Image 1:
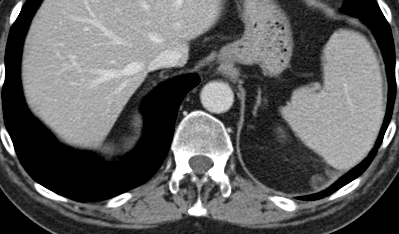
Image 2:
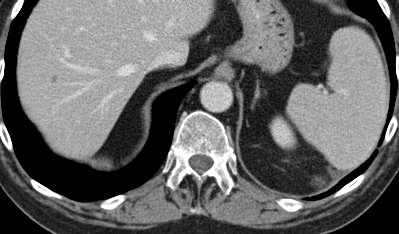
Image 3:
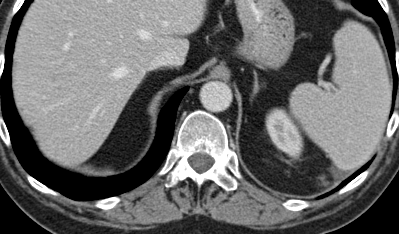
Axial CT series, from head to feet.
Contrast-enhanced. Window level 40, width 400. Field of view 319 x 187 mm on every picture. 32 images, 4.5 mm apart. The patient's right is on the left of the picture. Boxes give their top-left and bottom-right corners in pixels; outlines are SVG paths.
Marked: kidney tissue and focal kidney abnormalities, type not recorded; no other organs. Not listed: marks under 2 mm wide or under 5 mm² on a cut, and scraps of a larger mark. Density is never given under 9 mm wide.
Left kidney: first seen on image 2. On image 3, left kidney x1=263 y1=107 x2=305 y2=162. Images 1 to 3: no lesion recorded.
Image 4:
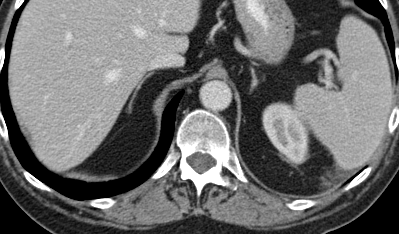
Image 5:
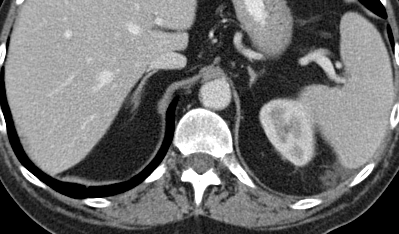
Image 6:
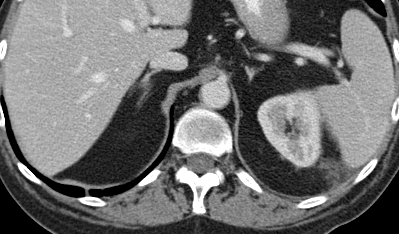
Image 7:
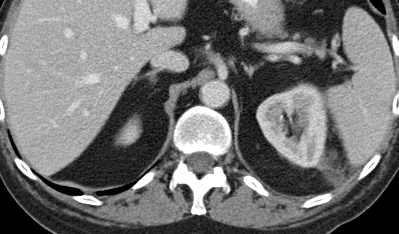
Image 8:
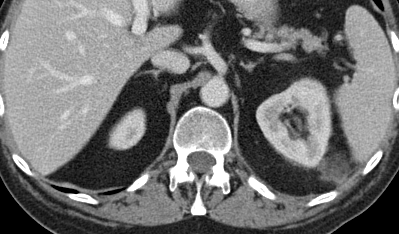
The right kidney comes into view on image 7. Image 5: left kidney x1=257 y1=97 x2=316 y2=169. A lesion on the left continues beyond image 8.
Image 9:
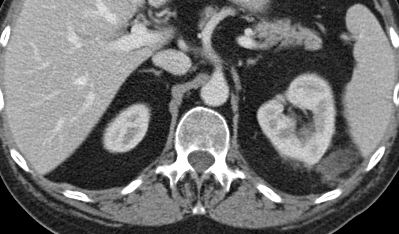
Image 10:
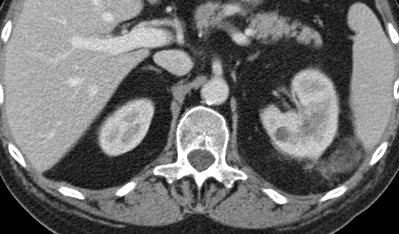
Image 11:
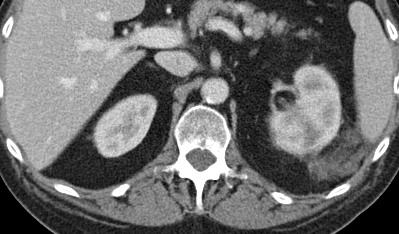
Image 11: right kidney x1=91 y1=92 x2=159 y2=159. 12 x 12 mm lesion of the left kidney, on images 9 to 10, widest on image 10 at x1=273 y1=125 x2=289 y2=141; average density 20 HU, close to water in density, lower than the kidney tissue beside it (about 125 HU). A further lesion on the left goes on past image 11.
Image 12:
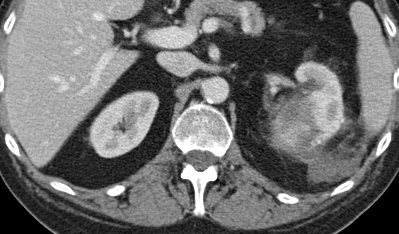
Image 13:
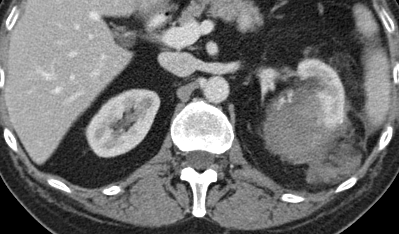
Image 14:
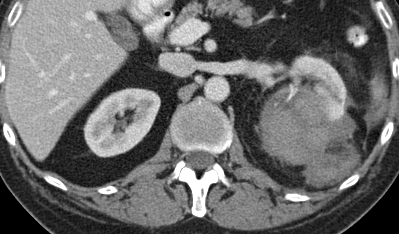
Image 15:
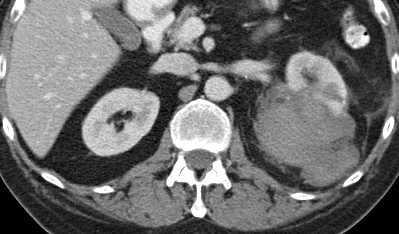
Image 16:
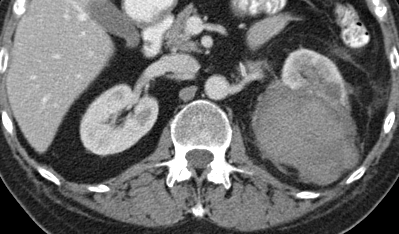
Image 13: right kidney x1=84 y1=87 x2=162 y2=159 and left kidney outline M309 58L326 63L337 73L342 82L344 89V100L345 102L347 100V119L344 120L342 124H339L336 127L325 128L323 126L322 114L318 109L317 94L311 89L305 87H297L299 83L296 78L298 63Z. The left kidney shows a lesion that goes on past image 16.
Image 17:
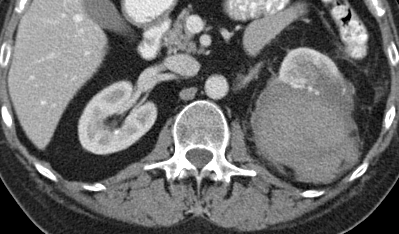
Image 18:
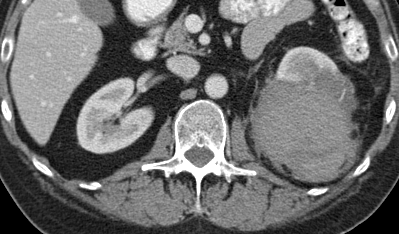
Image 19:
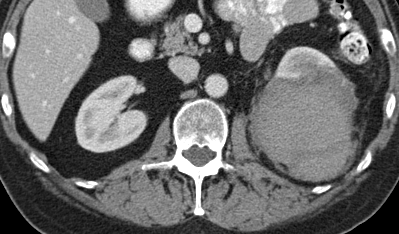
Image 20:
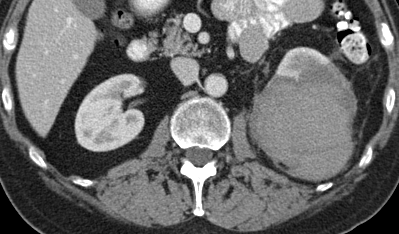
On image 18, right kidney x1=75 y1=76 x2=156 y2=155 and left kidney outline M298 47H308L316 49L317 51L331 58L339 70L330 71L324 68L319 69L317 67H311L305 71L302 79L300 80L293 81L275 79L282 59L289 49Z. The left kidney shows a lesion that goes on past image 20.
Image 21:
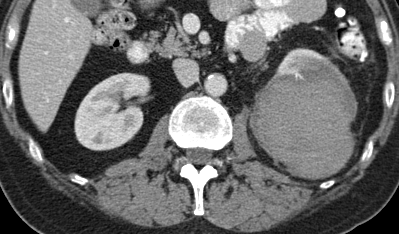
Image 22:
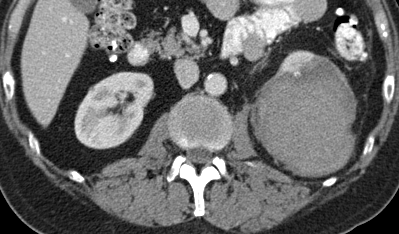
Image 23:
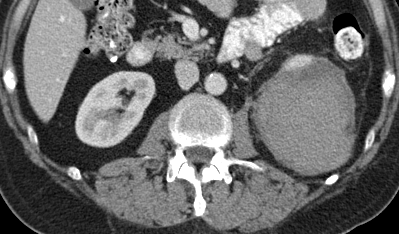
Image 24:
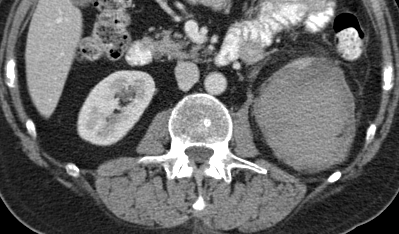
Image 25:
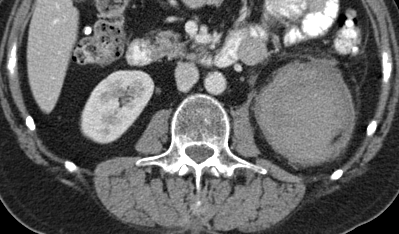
On image 23, right kidney x1=73 y1=70 x2=157 y2=149 and left kidney outline M298 54H308L314 56L315 59L309 65L303 67L280 69L287 60Z. Lesion of the right kidney, anterolateral part, at the junction of the lower pole and interpolar region, 6 x 4 mm, seen on image 22, x1=88 y1=85 x2=96 y2=92. The left kidney shows a lesion that goes on past image 25. The left kidney ends on image 24.
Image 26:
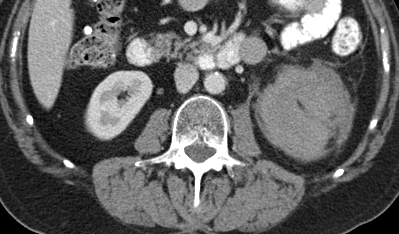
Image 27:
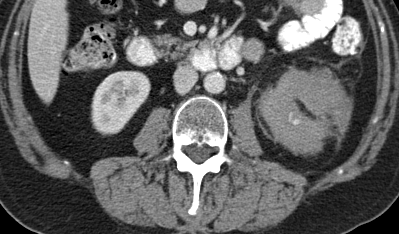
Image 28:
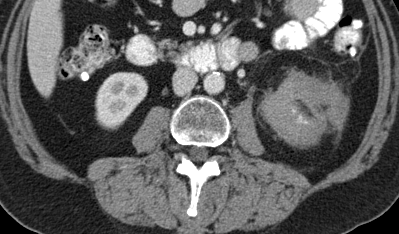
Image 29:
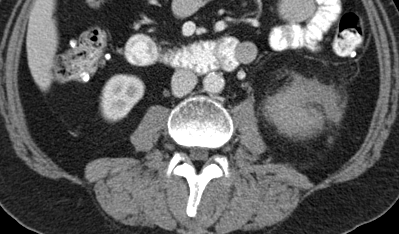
On image 28, right kidney x1=94 y1=71 x2=150 y2=131. The left kidney shows a lesion that goes on past image 29.
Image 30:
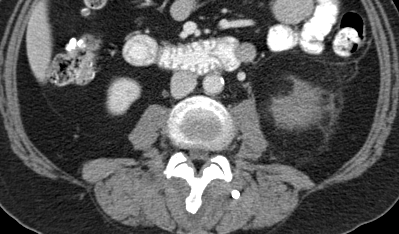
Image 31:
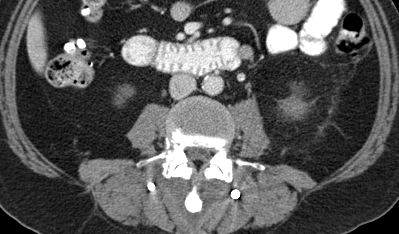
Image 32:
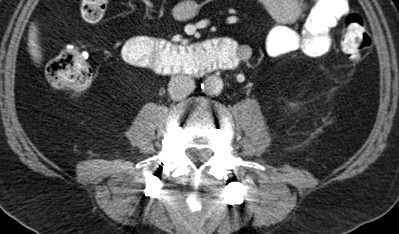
On image 30, right kidney x1=105 y1=76 x2=144 y2=118. The left kidney has a lesion of 96 x 84 mm, on images 6 to 31, widest on image 21 at outline M315 59L327 60L330 63H333L343 74L352 92H354L356 99V114L354 115V118L353 117L351 121V138L353 143V150L346 165L339 172L331 176L320 179H308L295 175L292 173L293 172L291 170H289L292 168L289 166L270 158L271 156L262 146L259 143L258 144L255 138L251 129V115L252 117L254 103L257 95L274 76L277 74H286L300 79L303 76V74L300 72L299 68L303 63Z; mean about 60 HU, lower than the kidney tissue beside it (about 115 HU). The right kidney ends on image 30.
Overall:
Right kidney: about 12 cm long, about 190 mL of kidney tissue, one marked lesion.
Left kidney: about 140 mL of kidney tissue, two marked lesions.